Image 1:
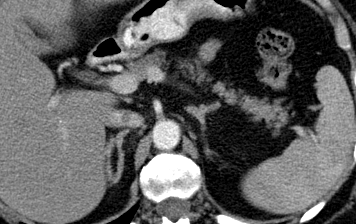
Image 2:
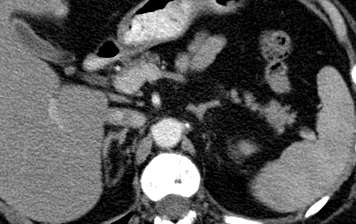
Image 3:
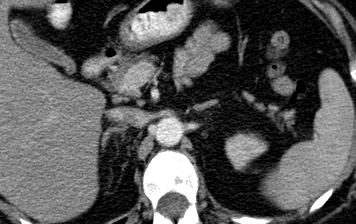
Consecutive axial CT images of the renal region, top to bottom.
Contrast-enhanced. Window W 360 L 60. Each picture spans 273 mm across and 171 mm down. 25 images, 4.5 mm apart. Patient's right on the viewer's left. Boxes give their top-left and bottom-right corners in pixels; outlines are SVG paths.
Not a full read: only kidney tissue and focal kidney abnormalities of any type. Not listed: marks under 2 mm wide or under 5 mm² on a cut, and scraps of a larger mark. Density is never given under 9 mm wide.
Left kidney: first seen on image 2. Image 2: left kidney x1=237 y1=140 x2=257 y2=156. Images 1 to 3: no lesion recorded.
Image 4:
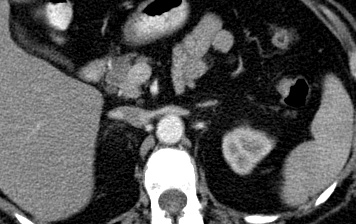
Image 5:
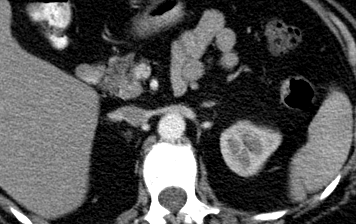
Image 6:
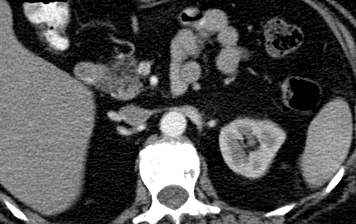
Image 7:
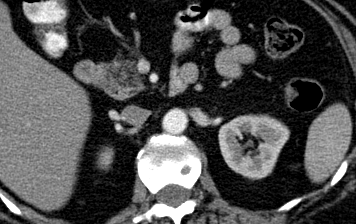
The right kidney comes into view on image 7. On image 4, left kidney x1=220 y1=125 x2=277 y2=177. No lesion is marked on images 4 to 7.
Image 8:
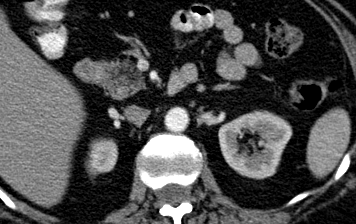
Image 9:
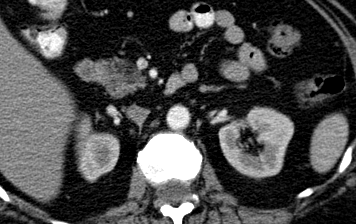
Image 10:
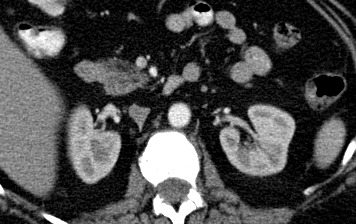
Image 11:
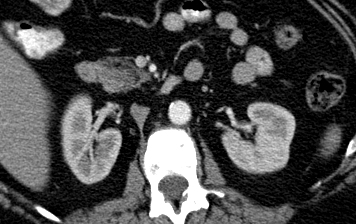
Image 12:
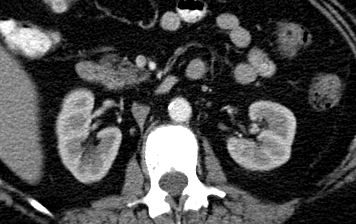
On image 12, right kidney x1=55 y1=88 x2=124 y2=185 and left kidney x1=224 y1=99 x2=298 y2=172. Images 8 to 12: no lesion recorded.
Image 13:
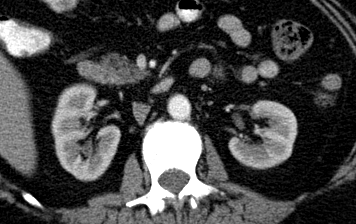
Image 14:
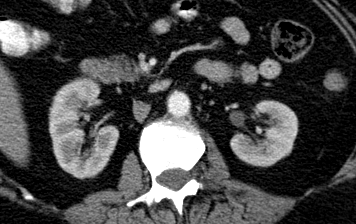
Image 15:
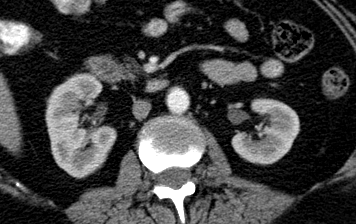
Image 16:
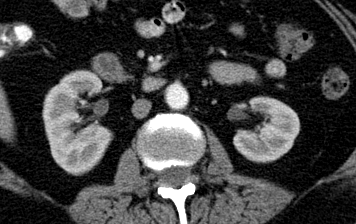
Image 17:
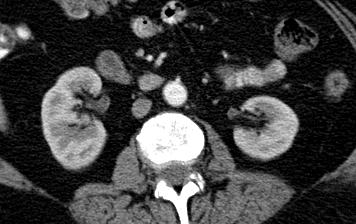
On image 13, right kidney x1=49 y1=82 x2=122 y2=183 and left kidney x1=227 y1=98 x2=299 y2=170. Images 13 to 17: no lesion recorded.
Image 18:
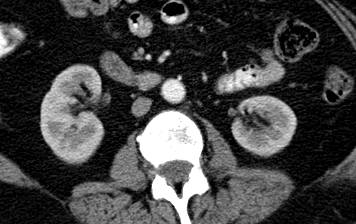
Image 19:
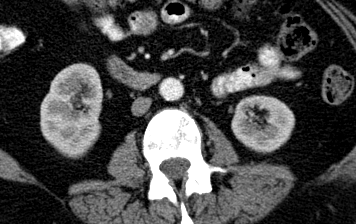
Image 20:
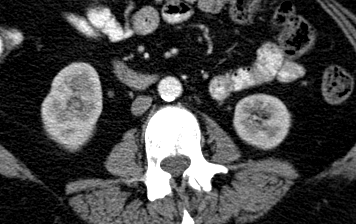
On image 18, right kidney x1=37 y1=63 x2=106 y2=166 and left kidney x1=231 y1=94 x2=299 y2=159. No lesion is marked on images 18 to 20.
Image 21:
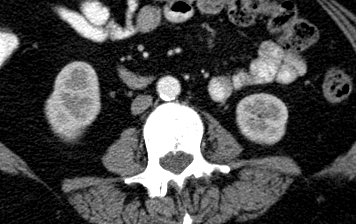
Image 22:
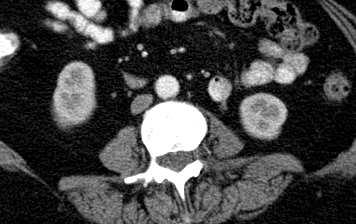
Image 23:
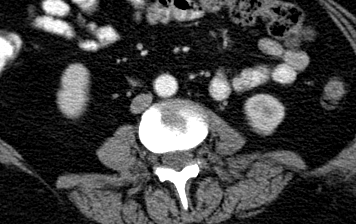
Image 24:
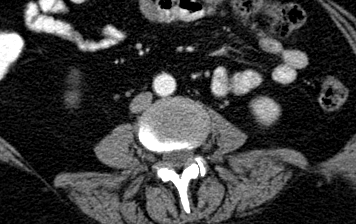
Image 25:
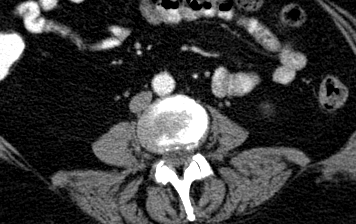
Images 21 to 25: no lesion recorded. The left kidney ends on image 24. The right kidney ends on image 24.
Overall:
Right kidney: about 140 mL of kidney tissue, no marked lesions.
The left kidney measures about 11.5 cm from pole to pole (tissue volume about 140 mL), with no marked lesions.